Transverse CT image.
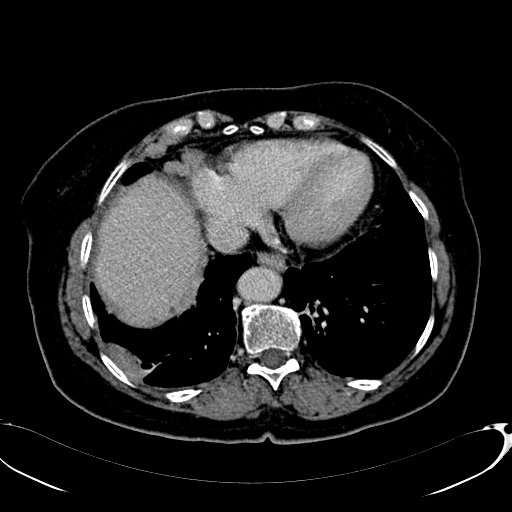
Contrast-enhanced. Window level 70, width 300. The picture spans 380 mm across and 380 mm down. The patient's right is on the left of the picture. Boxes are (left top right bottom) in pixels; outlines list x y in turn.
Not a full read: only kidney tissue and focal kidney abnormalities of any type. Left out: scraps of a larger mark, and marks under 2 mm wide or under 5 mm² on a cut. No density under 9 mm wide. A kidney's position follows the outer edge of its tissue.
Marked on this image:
No kidney is on this slice, which lies roughly 7 cm above the level of the kidneys.